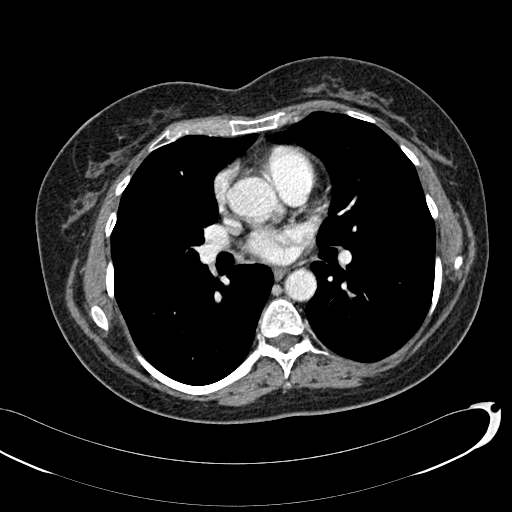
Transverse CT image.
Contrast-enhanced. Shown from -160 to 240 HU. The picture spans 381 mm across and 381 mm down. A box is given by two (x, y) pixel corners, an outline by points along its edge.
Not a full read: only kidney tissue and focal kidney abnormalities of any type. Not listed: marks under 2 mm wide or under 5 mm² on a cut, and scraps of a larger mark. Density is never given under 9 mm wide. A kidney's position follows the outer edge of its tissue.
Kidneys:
This slice is about 14 cm above the level of the kidneys and shows no kidney.